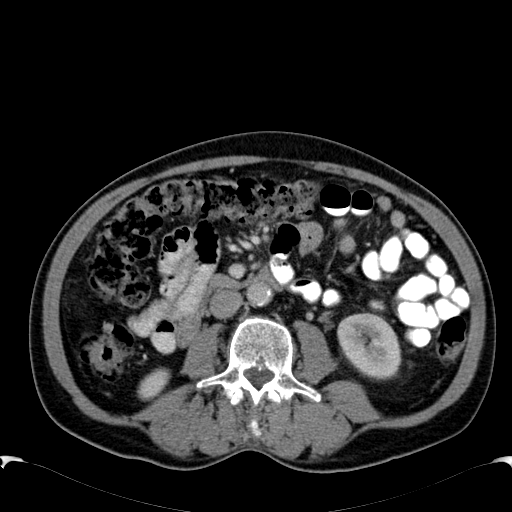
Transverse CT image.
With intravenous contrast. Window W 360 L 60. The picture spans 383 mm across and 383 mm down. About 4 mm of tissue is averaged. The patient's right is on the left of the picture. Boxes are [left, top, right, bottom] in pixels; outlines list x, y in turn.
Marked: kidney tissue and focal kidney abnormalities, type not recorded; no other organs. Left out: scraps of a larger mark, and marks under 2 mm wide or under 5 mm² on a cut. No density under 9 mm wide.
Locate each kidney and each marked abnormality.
Right kidney tissue: outline [156, 370, 167, 371, 168, 381, 165, 387, 156, 396, 154, 396, 150, 399, 142, 399, 138, 394, 138, 387, 148, 375], cut through its lower pole. Left kidney tissue: outline [355, 314, 371, 314, 379, 317, 394, 331, 399, 344, 401, 363, 399, 368, 393, 375, 389, 377, 375, 377, 367, 374, 355, 366, 346, 356, 340, 343, 338, 327, 344, 319, 349, 316, 354, 316], cut through its lower pole.
No lesion is recorded in either kidney on this cut.